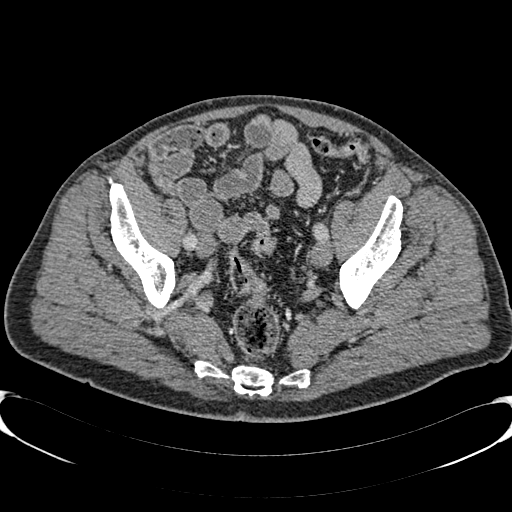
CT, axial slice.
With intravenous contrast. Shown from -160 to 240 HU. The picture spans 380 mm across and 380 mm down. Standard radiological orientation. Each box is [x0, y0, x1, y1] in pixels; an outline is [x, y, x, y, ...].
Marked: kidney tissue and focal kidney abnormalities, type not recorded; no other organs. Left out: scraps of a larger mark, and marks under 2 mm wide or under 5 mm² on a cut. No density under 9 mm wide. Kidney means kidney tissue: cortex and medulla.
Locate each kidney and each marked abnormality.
The slice lies below the level of the kidneys, by roughly 11 cm; no kidney tissue is cut.